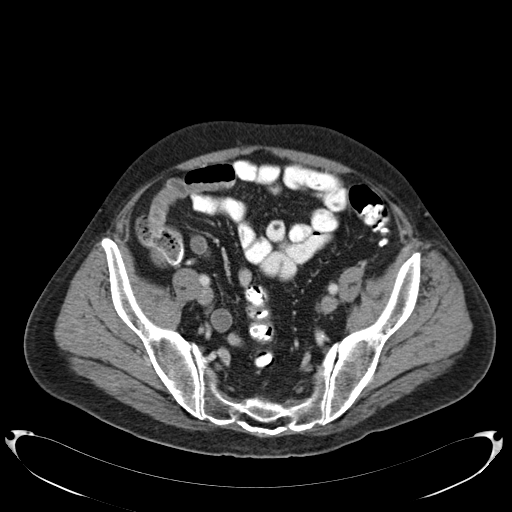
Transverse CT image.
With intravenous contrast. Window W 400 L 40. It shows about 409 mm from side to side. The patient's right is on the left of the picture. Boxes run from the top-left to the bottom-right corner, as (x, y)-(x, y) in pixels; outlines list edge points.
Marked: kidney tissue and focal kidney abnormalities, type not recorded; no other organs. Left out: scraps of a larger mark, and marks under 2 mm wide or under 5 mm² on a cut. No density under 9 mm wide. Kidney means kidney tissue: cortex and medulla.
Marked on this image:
The slice lies below the level of the kidneys, by roughly 11 cm; no kidney tissue is cut.